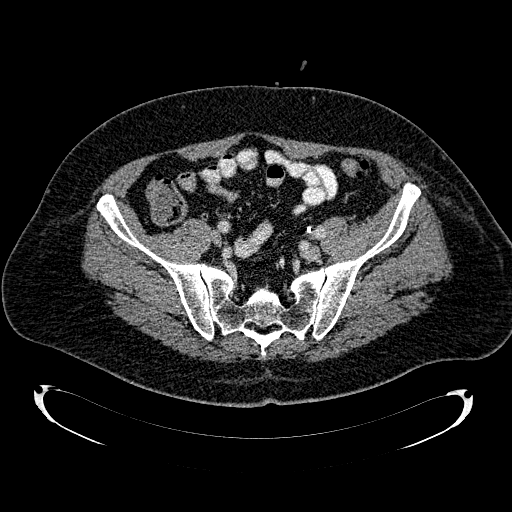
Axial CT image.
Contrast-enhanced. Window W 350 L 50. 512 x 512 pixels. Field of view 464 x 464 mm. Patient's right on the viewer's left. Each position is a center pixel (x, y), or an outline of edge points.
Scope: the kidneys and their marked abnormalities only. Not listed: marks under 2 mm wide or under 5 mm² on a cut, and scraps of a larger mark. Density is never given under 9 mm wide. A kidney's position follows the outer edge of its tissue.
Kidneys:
The slice lies below the level of the kidneys, by roughly 11 cm; no kidney tissue is cut.